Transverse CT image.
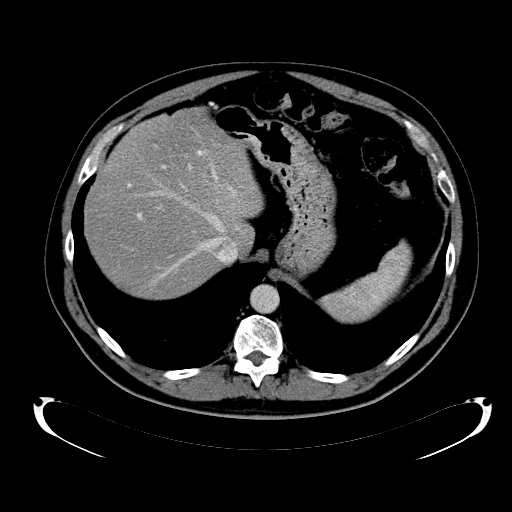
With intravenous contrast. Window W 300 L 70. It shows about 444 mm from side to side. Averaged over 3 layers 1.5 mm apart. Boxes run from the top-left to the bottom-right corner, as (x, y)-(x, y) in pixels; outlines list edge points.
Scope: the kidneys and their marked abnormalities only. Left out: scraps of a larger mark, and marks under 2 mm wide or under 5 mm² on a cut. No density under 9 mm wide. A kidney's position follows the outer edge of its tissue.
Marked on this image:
The slice lies above the level of the kidneys, by roughly 5 cm; no kidney tissue is cut.